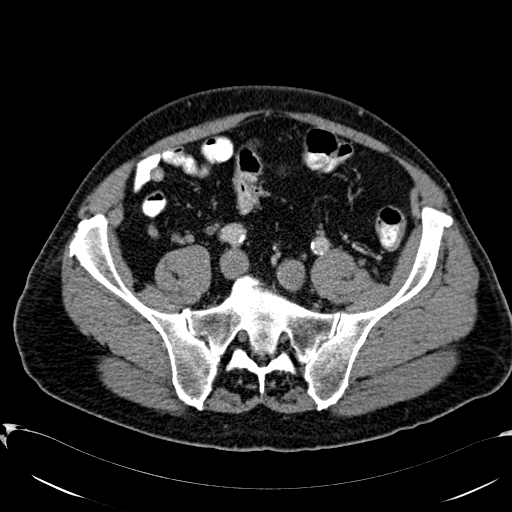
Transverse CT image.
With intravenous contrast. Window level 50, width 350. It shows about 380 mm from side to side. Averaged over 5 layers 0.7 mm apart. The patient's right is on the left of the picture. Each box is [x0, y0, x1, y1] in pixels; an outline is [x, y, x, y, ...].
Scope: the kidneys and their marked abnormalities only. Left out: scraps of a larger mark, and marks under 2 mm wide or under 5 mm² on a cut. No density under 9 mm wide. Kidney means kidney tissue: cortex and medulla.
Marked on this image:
The slice lies below the level of the kidney, by about 9 cm; no kidney tissue is cut.